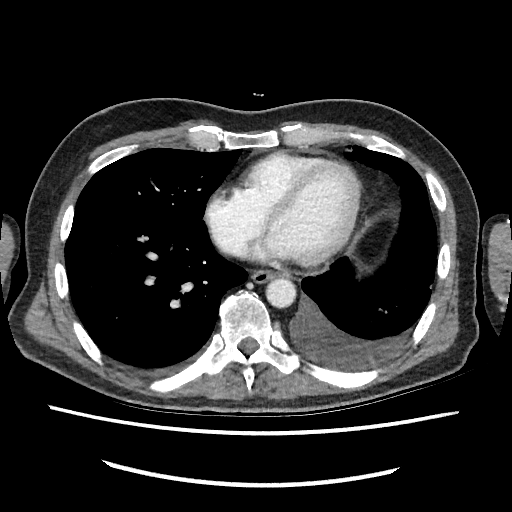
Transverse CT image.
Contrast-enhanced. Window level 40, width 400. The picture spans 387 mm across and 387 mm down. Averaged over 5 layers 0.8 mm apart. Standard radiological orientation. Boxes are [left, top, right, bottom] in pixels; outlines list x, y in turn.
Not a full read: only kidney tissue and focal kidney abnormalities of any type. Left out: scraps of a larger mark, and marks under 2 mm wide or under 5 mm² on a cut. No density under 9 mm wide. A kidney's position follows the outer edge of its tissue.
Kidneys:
This slice is about 10 cm above the level of the kidney and shows no kidney.